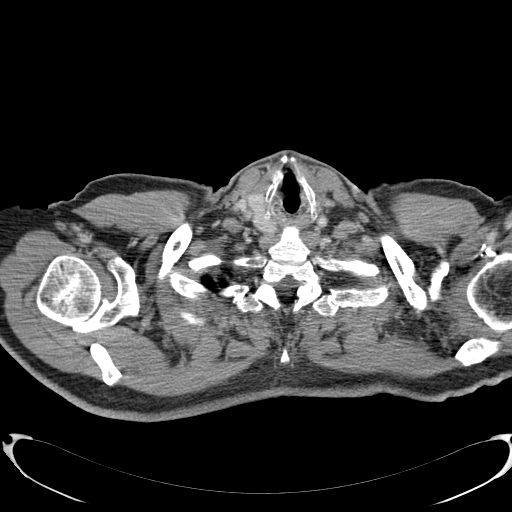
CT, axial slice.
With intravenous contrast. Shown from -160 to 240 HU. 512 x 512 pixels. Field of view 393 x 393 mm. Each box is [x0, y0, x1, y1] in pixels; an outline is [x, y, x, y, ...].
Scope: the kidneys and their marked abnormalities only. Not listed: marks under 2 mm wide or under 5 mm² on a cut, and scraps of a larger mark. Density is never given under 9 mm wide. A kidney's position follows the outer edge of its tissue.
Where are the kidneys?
No kidney is on this slice, which lies about 30 cm above the level of the kidneys.
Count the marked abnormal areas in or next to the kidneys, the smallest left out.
None.